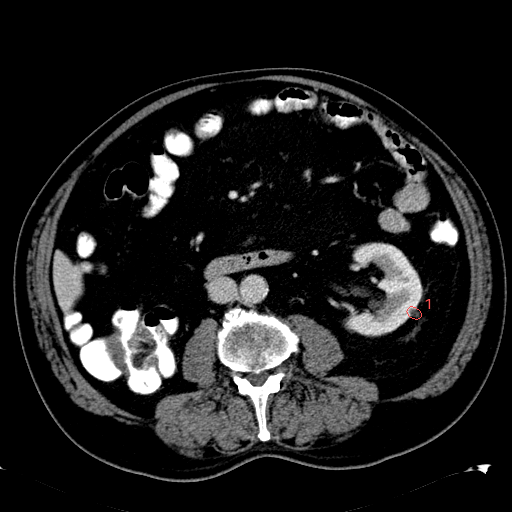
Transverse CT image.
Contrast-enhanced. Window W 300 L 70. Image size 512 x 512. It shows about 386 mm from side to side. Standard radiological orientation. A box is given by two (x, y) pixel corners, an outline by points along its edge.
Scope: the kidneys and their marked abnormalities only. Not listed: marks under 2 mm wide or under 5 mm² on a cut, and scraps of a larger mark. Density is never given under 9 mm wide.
There is no right kidney. The left renal parenchyma is at (342, 241)-(424, 338), at the level of its interpolar region.
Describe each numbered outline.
1. The left kidney has an abnormality of 10 mm, posterolateral part.